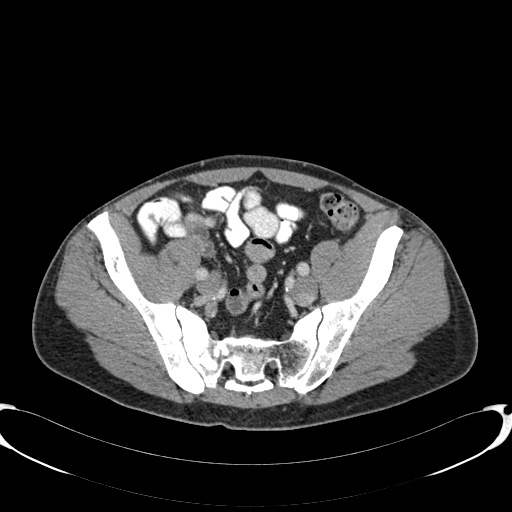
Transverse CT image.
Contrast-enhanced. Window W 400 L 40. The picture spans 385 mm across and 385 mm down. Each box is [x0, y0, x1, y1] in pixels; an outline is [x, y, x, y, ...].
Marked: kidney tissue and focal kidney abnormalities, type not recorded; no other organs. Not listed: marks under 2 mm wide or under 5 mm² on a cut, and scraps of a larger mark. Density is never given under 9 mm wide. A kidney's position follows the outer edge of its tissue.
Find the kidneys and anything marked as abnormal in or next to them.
The slice lies below the level of the kidneys, by about 9 cm; no kidney tissue is cut.